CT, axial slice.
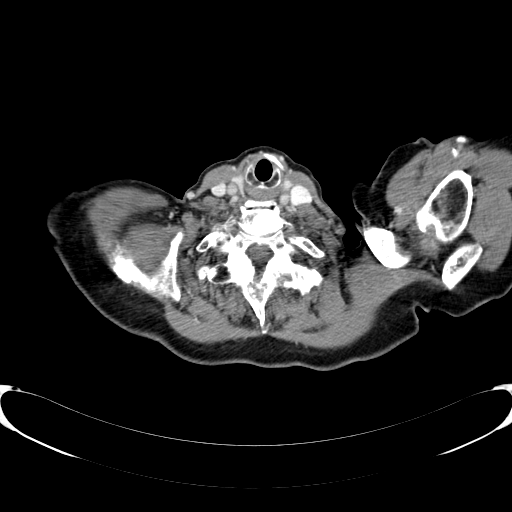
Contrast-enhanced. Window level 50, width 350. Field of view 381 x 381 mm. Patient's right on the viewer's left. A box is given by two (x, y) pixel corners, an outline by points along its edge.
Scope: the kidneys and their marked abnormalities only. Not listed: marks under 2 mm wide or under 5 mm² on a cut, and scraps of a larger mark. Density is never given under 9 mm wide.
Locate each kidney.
This slice is about 21 cm above the level of the kidneys and shows no kidney.
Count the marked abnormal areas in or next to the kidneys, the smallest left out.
None.